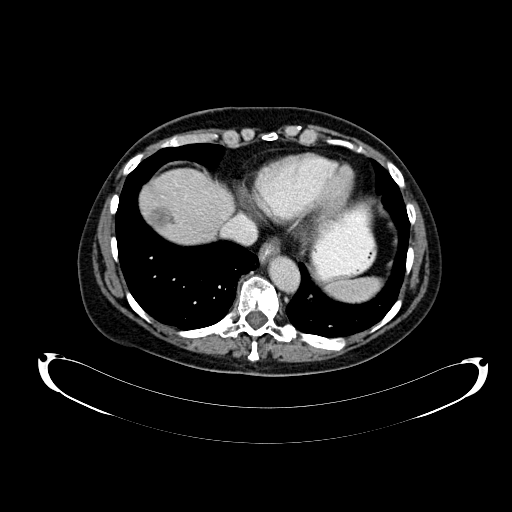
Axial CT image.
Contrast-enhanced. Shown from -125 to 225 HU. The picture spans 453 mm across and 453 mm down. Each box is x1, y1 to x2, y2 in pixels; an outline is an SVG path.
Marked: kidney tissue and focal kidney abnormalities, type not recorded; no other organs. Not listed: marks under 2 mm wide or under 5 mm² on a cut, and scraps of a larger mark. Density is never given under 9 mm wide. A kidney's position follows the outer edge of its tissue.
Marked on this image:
No kidney is on this slice, which lies roughly 6 cm above the level of the kidneys.